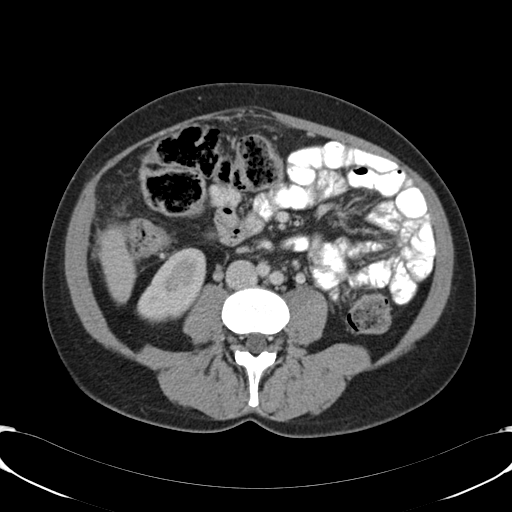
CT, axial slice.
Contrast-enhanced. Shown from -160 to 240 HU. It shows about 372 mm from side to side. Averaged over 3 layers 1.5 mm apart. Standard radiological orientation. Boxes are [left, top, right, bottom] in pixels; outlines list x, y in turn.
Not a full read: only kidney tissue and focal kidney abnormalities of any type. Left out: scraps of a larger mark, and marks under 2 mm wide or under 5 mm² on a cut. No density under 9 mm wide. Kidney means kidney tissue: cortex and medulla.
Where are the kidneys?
Right kidney tissue: [134, 246, 209, 325], at the level of its lower pole. No left kidney on this image.
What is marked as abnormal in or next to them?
The right kidney shows no marked lesion here.